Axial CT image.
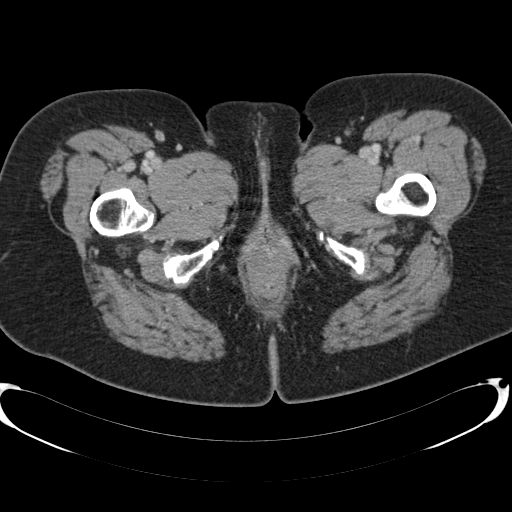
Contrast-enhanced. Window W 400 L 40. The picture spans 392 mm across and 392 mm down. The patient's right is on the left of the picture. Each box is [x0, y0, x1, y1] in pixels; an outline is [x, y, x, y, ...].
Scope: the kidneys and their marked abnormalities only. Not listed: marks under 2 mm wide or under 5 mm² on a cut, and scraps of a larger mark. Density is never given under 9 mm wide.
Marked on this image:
This slice is roughly 22 cm below the level of the kidneys and shows no kidney.